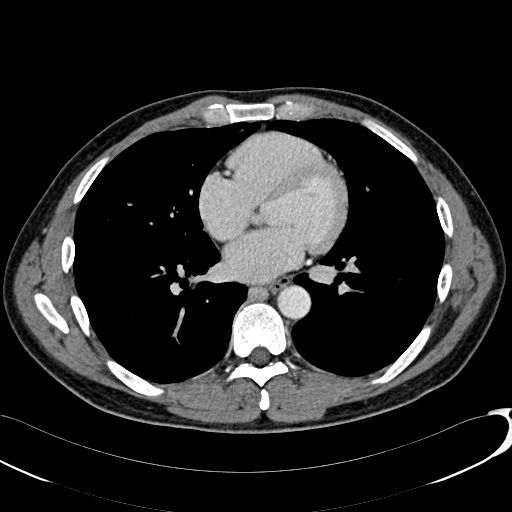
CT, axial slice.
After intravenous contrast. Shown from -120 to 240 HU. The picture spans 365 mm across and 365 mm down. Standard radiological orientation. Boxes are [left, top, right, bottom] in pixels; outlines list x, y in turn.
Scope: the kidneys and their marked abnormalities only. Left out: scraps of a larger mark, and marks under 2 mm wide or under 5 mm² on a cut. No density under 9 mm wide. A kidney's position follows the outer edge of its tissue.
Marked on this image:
This slice is roughly 12 cm above the level of the kidneys and shows no kidney.